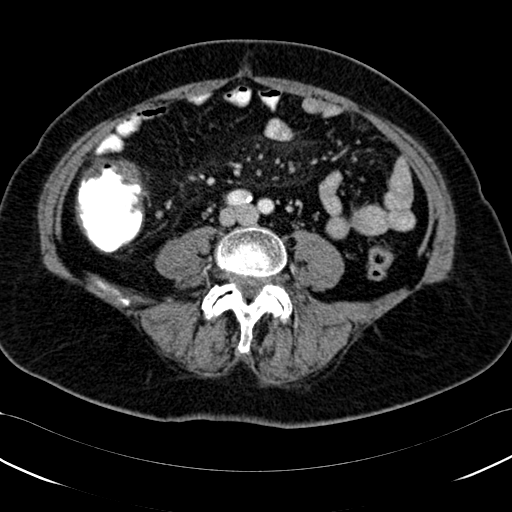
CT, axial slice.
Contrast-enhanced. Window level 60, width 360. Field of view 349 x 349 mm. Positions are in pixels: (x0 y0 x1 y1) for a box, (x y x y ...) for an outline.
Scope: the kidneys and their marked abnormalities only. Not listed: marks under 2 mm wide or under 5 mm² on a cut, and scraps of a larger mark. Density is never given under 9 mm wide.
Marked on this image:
The slice lies below the level of the kidneys, by less than 3 cm; no kidney tissue is cut.